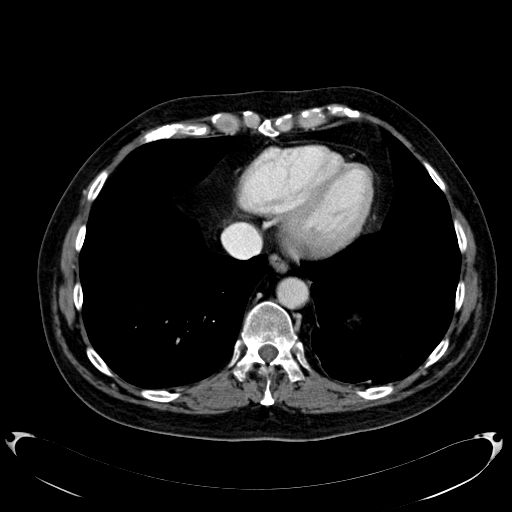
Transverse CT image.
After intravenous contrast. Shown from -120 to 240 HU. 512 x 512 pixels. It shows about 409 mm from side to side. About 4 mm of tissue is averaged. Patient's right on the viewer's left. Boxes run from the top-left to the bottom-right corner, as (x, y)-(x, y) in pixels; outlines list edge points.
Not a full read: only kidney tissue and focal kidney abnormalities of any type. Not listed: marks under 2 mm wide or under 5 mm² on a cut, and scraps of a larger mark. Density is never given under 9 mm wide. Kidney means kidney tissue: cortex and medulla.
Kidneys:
The slice lies above the level of the kidneys, by about 3 cm; no kidney tissue is cut.